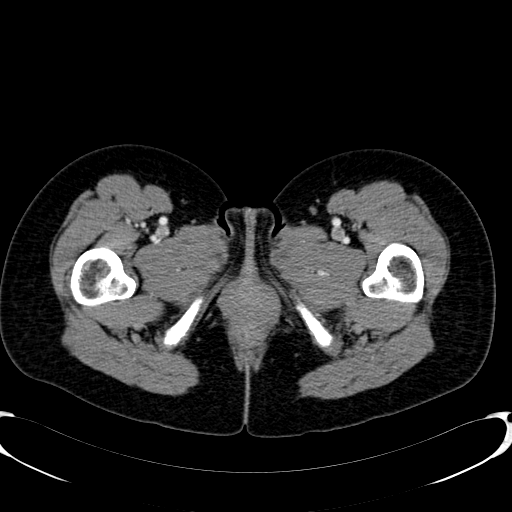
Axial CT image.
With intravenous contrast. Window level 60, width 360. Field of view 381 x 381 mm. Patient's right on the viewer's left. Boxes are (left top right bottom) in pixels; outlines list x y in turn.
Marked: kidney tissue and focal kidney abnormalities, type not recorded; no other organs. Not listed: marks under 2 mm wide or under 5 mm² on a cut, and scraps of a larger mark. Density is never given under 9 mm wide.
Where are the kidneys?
No kidney is on this slice, which lies roughly 24 cm below the level of the kidneys.
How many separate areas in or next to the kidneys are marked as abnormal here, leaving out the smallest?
None.